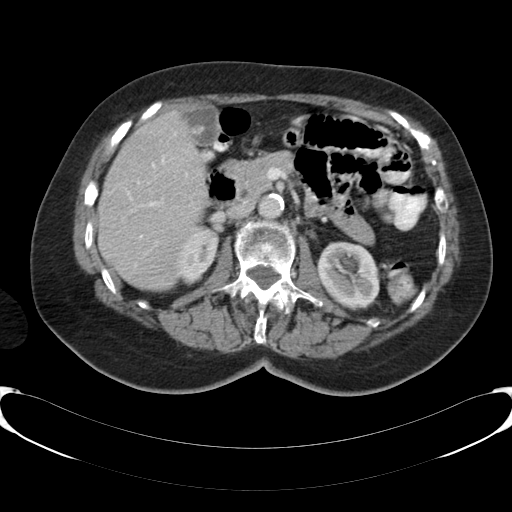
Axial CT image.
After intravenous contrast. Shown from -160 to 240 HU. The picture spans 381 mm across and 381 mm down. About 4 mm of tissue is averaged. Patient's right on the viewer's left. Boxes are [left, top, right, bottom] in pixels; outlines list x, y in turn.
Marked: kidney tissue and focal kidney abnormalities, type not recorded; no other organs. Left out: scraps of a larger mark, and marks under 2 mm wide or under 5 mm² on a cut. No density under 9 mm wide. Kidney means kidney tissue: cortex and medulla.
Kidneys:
The right renal parenchyma is at [178, 228, 220, 284], cut through its upper third. Left kidney tissue: [316, 240, 381, 309]; the slice crosses its lower third.